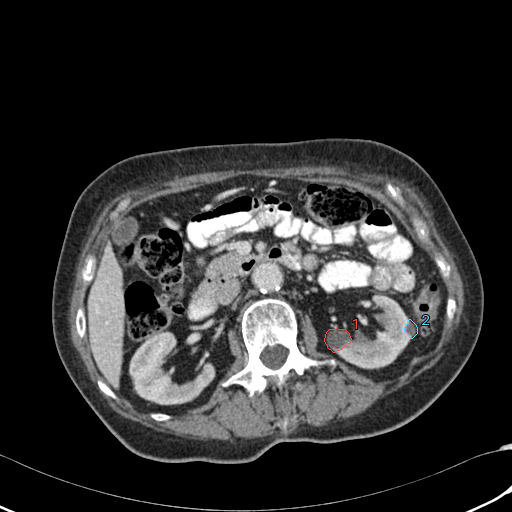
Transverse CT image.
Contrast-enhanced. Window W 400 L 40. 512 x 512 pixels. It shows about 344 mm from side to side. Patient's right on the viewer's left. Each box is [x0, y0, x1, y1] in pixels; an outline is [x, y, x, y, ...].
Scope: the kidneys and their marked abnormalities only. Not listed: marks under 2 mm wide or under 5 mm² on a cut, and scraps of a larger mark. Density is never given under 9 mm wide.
Right kidney [128, 330, 217, 407], at the level of its middle third. Left kidney tissue: outline [377, 295, 385, 296, 391, 299, 402, 308, 406, 316, 408, 317, 409, 324, 406, 328, 406, 331, 411, 337, 408, 345, 403, 349, 390, 365, 381, 368, 363, 368, 345, 361, 336, 350, 341, 348, 352, 340, 354, 342, 370, 342, 375, 337, 375, 334, 378, 330, 383, 328, 381, 323, 381, 314, 372, 303, 372, 298], at the level of its middle third.
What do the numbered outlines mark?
1. 16 x 14 mm focal abnormality of the left kidney, medial part, average density 10 HU, near water density.
2. 11 x 7 mm focal abnormality of the left kidney, lateral part.